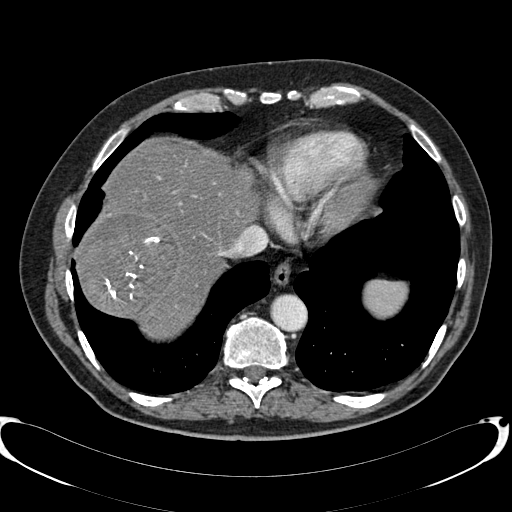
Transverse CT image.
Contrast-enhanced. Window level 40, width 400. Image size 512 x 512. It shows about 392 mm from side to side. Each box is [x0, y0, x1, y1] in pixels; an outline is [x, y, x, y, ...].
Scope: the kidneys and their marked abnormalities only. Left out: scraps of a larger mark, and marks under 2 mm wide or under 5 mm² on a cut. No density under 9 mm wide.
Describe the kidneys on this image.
This slice is about 6 cm above the level of the kidneys and shows no kidney.